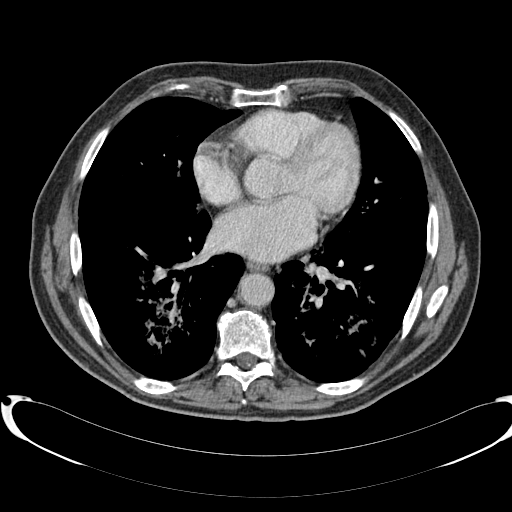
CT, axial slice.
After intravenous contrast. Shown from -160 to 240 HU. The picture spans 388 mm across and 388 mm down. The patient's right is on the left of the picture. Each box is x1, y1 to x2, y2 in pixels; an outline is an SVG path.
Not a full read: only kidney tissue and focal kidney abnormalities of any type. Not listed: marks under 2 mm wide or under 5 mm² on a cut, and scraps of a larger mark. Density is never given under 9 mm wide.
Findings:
This slice is about 13 cm above the level of the kidneys and shows no kidney.